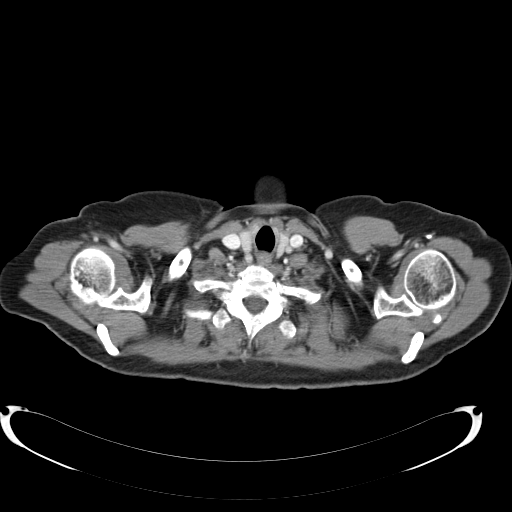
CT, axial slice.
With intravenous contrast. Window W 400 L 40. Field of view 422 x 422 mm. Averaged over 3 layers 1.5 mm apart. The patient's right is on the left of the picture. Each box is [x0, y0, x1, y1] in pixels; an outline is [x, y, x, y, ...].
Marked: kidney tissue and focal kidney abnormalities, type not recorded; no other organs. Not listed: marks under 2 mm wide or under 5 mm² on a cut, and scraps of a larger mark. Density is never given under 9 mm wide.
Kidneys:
This slice is roughly 23 cm above the level of the kidneys and shows no kidney.